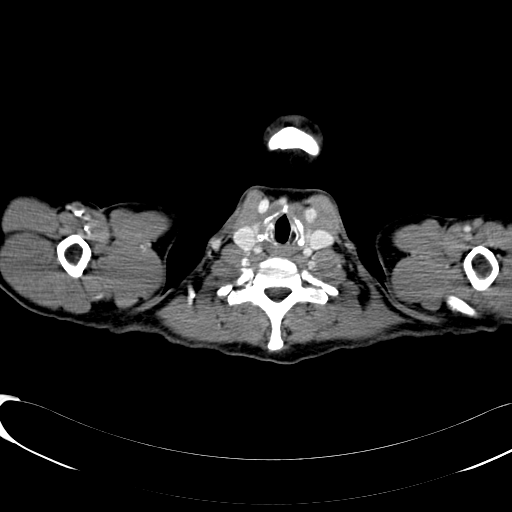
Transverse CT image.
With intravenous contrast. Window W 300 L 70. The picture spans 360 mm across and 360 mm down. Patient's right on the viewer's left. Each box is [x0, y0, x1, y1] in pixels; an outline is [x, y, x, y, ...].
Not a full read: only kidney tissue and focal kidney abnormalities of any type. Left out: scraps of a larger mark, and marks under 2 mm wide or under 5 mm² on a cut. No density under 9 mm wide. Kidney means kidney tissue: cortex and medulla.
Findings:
The slice lies above the level of the kidneys, by about 27 cm; no kidney tissue is cut.